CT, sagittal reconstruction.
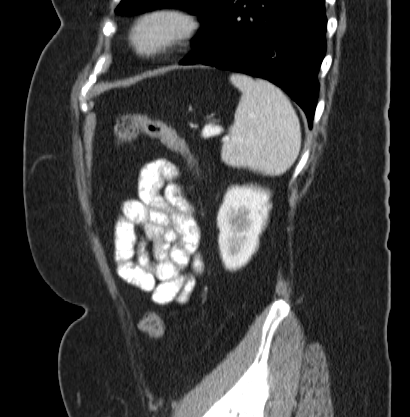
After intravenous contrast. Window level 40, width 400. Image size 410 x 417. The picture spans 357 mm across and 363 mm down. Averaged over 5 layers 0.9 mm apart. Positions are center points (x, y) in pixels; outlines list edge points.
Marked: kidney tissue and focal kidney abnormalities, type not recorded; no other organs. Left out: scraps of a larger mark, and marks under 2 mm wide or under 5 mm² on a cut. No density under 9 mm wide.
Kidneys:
Left kidney tissue: outline (250, 184) (270, 191) (272, 208) (270, 211) (270, 215) (268, 217) (266, 227) (259, 237) (259, 245) (257, 251) (250, 259) (247, 265) (245, 265) (241, 269) (230, 271) (225, 268) (219, 251) (219, 230) (217, 224) (218, 210) (228, 188) (231, 186) (247, 186).